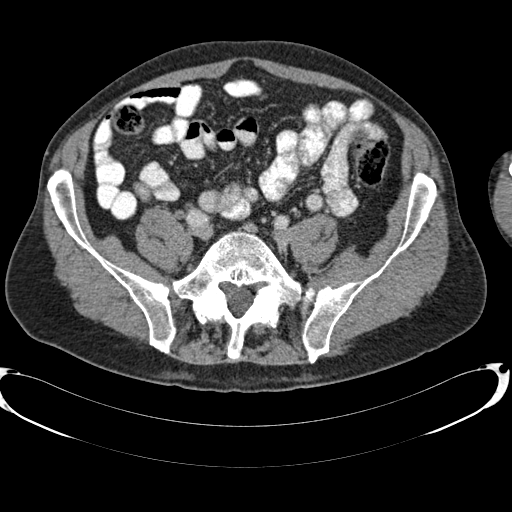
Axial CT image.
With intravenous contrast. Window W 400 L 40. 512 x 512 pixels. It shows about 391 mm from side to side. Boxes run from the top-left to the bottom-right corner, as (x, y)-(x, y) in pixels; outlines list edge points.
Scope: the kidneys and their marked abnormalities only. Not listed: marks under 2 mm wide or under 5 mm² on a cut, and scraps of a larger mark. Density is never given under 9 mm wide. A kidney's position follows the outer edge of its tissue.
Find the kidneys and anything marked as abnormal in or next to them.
This slice is roughly 5 cm below the level of the kidneys and shows no kidney.